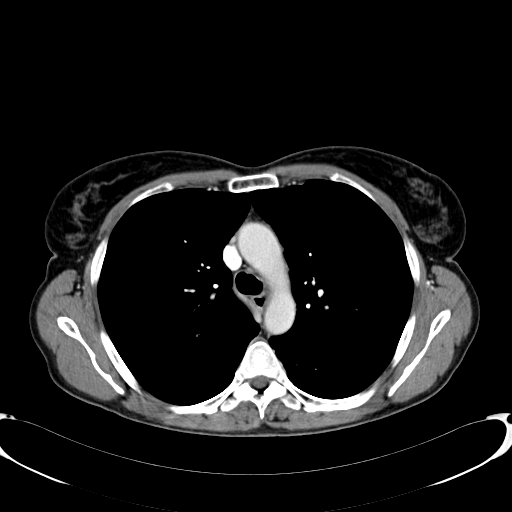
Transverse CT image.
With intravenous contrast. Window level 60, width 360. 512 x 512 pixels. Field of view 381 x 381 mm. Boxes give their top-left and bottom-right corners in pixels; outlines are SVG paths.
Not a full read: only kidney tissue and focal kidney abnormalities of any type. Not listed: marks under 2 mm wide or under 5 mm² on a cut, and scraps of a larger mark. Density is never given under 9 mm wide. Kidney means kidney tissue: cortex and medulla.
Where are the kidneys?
The slice lies above the level of the kidneys, by about 18 cm; no kidney tissue is cut.
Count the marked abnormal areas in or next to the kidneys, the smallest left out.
None.